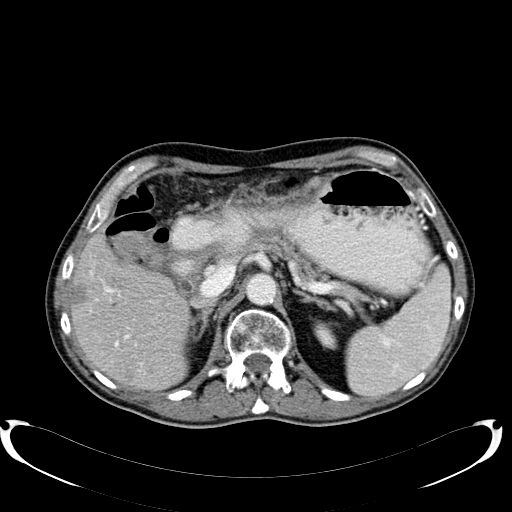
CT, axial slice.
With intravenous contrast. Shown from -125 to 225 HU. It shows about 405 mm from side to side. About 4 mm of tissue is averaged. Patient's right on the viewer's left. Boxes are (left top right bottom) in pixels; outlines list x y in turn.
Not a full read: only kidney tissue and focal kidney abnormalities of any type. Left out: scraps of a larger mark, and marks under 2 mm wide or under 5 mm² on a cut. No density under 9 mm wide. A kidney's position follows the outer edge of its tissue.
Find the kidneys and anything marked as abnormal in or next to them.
The right kidney is not seen on this cut. Left kidney (313 322 338 351); the slice crosses its upper pole.
The left kidney shows no marked focal abnormality here.